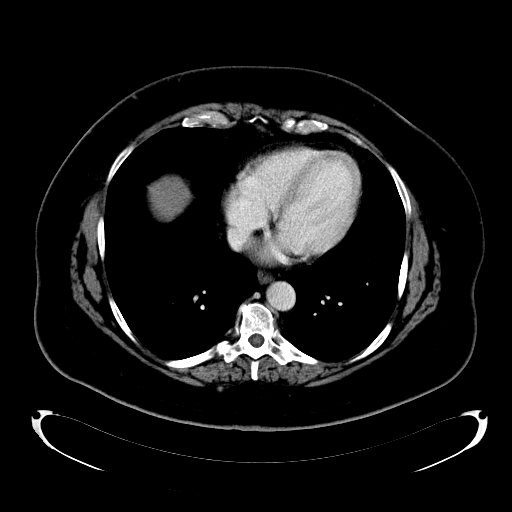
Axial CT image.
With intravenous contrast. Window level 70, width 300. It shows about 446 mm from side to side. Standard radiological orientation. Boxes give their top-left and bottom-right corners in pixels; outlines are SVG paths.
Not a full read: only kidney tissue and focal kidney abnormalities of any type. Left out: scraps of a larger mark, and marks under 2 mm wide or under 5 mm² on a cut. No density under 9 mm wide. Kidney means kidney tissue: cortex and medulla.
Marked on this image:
The slice lies above the level of the kidneys, by about 9 cm; no kidney tissue is cut.